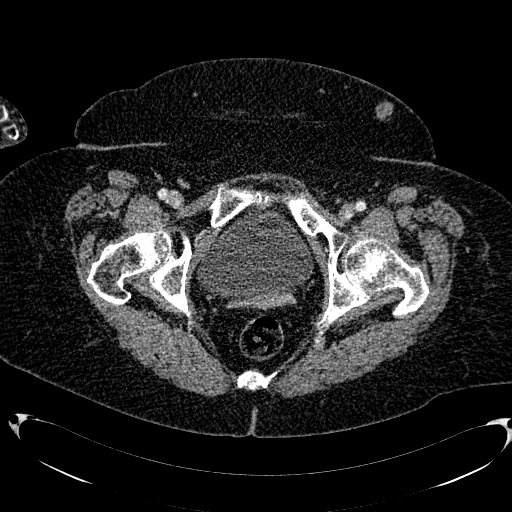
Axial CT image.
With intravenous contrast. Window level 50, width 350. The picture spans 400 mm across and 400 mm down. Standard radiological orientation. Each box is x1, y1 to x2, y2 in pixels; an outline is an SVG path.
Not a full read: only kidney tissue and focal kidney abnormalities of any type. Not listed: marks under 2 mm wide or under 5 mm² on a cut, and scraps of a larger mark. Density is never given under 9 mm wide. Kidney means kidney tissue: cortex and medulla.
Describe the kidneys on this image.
The slice lies below the level of the kidneys, by about 14 cm; no kidney tissue is cut.